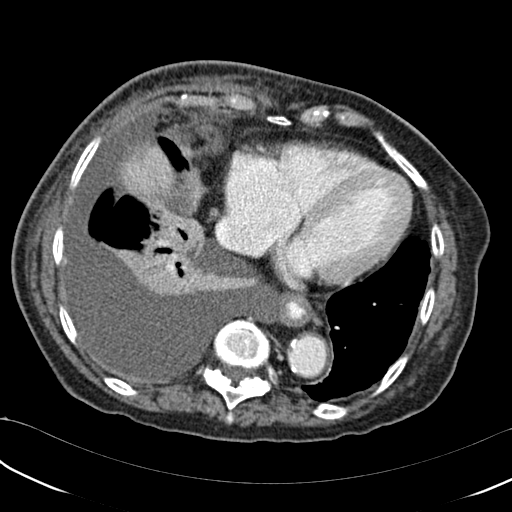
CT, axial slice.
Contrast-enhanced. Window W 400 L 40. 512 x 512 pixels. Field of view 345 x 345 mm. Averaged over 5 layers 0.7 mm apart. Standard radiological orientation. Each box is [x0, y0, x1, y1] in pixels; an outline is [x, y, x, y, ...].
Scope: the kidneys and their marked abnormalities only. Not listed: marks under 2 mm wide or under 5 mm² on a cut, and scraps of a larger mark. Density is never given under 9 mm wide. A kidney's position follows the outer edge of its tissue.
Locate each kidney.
This slice is about 5 cm above the level of the kidney and shows no kidney.
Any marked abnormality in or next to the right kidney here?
No.
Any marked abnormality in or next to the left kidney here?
No.